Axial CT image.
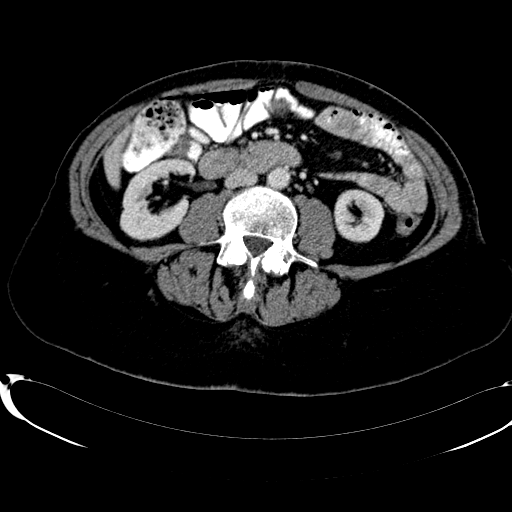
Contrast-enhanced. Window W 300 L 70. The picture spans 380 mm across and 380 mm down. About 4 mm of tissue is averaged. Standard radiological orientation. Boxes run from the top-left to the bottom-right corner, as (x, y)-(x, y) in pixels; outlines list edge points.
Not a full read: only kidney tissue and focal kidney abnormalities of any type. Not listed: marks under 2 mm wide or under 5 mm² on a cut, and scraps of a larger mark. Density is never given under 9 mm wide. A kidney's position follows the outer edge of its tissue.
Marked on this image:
The right renal parenchyma is at (119, 158)-(197, 242); the slice crosses its interpolar region. The left renal parenchyma is at (333, 188)-(386, 245); the slice crosses its lower pole.
No focal lesion is recorded in either kidney on this cut.